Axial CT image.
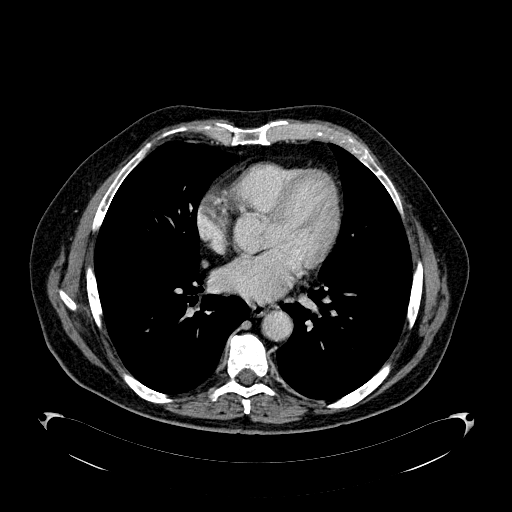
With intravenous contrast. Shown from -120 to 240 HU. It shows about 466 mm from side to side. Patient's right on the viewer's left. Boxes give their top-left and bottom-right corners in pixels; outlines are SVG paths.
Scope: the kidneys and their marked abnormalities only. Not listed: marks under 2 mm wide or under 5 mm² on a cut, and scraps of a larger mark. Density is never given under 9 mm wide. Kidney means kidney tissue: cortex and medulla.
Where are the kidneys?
No kidney is on this slice, which lies roughly 15 cm above the level of the kidneys.
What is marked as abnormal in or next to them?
None.